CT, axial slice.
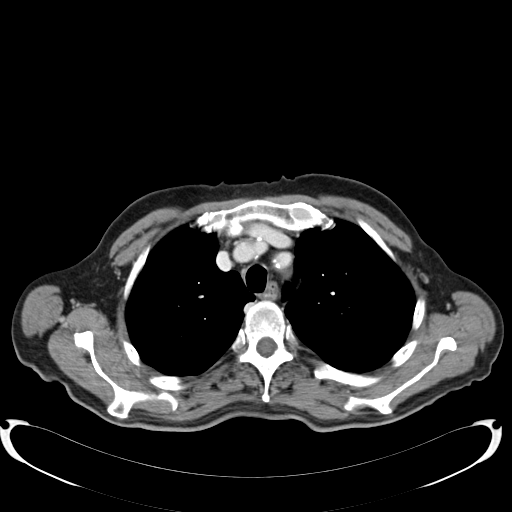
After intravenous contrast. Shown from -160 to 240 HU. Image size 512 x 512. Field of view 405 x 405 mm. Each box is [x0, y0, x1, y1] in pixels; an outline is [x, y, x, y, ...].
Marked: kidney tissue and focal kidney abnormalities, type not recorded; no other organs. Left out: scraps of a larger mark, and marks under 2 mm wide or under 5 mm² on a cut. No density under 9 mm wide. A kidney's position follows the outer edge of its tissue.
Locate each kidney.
This slice is roughly 24 cm above the level of the kidney and shows no kidney.
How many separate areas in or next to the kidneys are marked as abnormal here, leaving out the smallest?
None.